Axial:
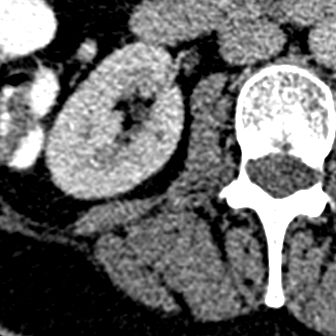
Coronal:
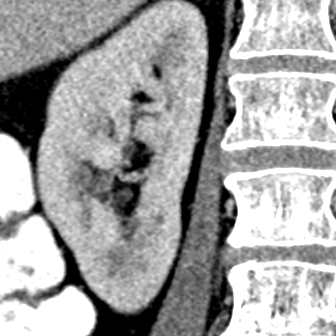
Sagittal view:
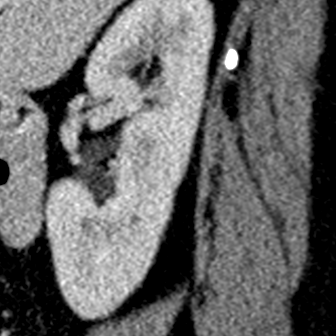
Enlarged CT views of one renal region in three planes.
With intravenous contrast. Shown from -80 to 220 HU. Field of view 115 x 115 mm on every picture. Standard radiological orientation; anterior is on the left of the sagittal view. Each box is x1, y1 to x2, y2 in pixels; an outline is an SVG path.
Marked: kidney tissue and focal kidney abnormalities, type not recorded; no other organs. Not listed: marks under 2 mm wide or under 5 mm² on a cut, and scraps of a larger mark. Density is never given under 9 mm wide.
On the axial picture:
The right renal parenchyma is at x1=43 y1=39 x2=186 y2=201.
| Finding | Site and notes | Size | Density | Location |
|---|---|---|---|---|
| abnormality, right kidney | smaller than 5 mm in this plane | - | - | x1=153 y1=127 x2=166 y2=143 |
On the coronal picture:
The right renal parenchyma is at x1=34 y1=0 x2=211 y2=317.
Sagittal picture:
Right kidney tissue: x1=42 y1=0 x2=217 y2=322.
| Finding | Site and notes | Size | Density | Location |
|---|---|---|---|---|
| abnormality, right kidney | under 5 mm on this cut | - | - | x1=128 y1=213 x2=142 y2=224 |